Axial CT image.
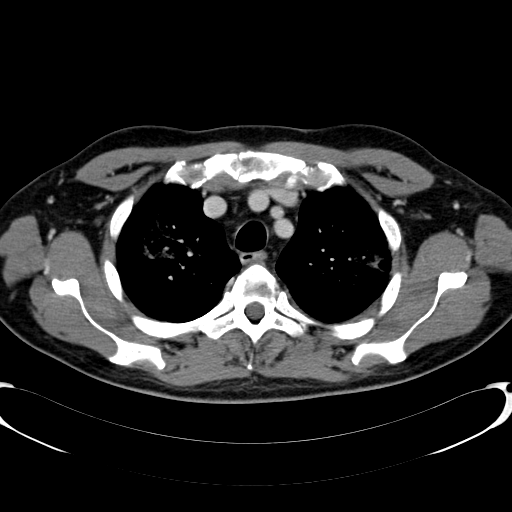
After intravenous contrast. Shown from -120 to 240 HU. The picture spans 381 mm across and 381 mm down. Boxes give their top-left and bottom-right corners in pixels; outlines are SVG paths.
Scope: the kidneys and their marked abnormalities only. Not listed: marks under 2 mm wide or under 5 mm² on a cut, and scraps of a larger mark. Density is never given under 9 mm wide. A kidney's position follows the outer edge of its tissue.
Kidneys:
This slice is about 19 cm above the level of the kidneys and shows no kidney.